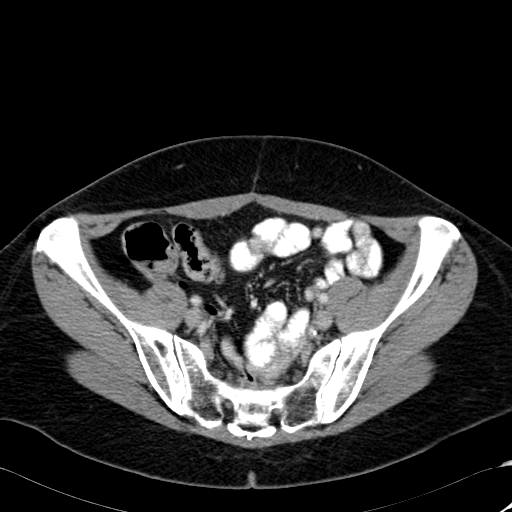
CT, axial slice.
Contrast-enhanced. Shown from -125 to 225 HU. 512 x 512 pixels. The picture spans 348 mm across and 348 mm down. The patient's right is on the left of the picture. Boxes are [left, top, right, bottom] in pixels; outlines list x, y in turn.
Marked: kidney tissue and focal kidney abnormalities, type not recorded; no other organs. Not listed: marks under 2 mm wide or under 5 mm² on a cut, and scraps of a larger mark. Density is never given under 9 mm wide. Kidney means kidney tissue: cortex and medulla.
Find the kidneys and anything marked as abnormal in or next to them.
The slice lies below the level of the kidneys, by roughly 5 cm; no kidney tissue is cut.